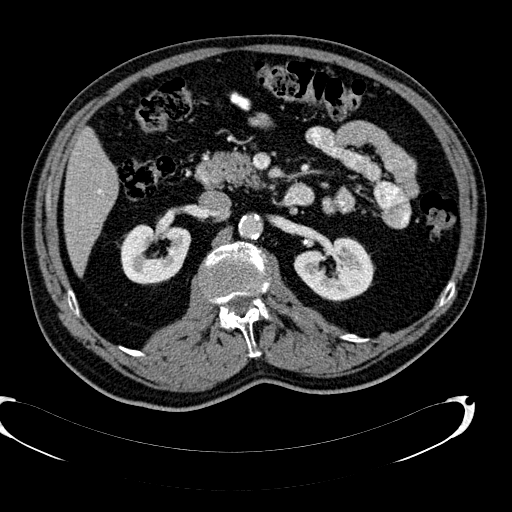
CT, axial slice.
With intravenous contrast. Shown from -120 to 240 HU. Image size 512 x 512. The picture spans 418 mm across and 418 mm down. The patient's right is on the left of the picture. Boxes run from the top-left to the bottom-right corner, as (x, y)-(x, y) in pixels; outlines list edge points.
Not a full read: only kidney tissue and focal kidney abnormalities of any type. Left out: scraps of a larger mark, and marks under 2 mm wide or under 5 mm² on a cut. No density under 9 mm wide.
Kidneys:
Right kidney (120, 223)-(193, 286). Left kidney (292, 237)-(376, 302).
No focal abnormality is recorded in either kidney on this cut.